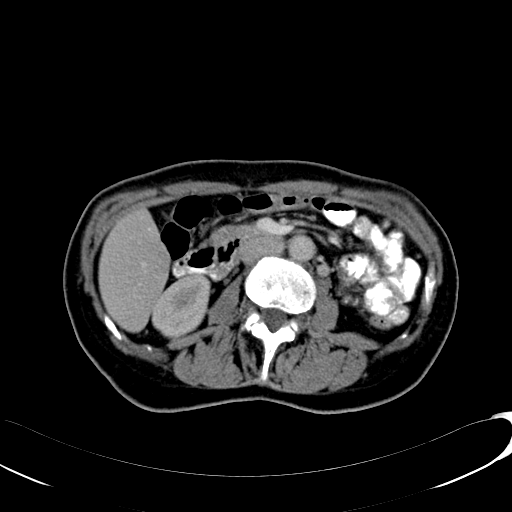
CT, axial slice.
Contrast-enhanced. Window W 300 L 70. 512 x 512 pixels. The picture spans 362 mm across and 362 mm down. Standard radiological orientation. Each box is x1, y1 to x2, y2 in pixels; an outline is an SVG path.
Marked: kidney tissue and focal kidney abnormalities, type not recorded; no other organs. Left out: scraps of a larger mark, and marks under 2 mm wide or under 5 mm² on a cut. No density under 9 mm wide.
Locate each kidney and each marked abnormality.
Right kidney x1=151 y1=272 x2=213 y2=340, cut through its lower pole. The left kidney is not seen on this cut.
The right kidney shows no marked focal abnormality here.